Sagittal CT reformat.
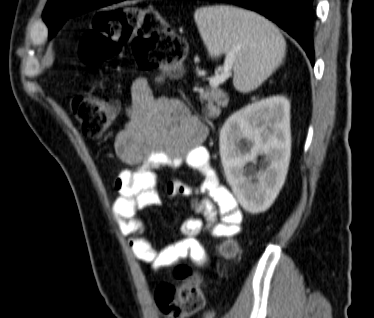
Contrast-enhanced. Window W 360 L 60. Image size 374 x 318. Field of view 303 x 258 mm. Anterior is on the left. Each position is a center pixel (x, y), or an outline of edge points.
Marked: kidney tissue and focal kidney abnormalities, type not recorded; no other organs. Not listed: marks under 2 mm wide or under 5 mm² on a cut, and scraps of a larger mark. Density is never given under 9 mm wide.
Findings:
Left kidney tissue: outline (273, 96) (283, 96) (287, 98) (290, 103) (292, 140) (291, 158) (288, 165) (286, 179) (276, 200) (271, 207) (265, 212) (259, 215) (251, 215) (246, 212) (241, 206) (238, 197) (235, 195) (226, 181) (220, 160) (219, 135) (220, 130) (225, 122) (234, 113) (243, 109) (245, 106) (253, 102).
No focal abnormality is marked in the left kidney on this image.